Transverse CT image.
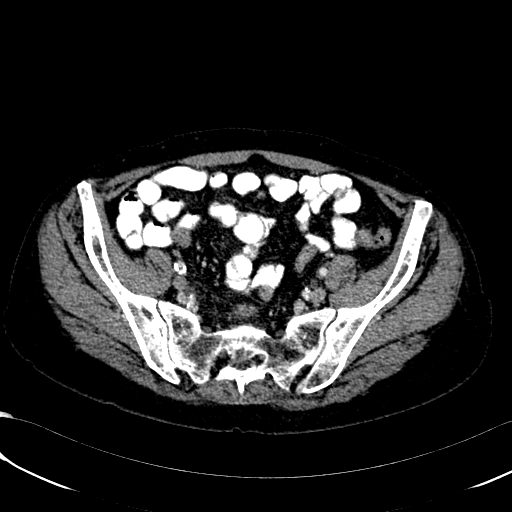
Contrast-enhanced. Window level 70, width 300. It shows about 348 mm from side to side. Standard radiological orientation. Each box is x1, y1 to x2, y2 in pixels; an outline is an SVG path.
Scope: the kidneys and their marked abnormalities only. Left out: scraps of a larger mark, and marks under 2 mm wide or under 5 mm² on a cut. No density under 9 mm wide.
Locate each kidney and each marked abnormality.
No kidney is on this slice, which lies about 8 cm below the level of the kidneys.